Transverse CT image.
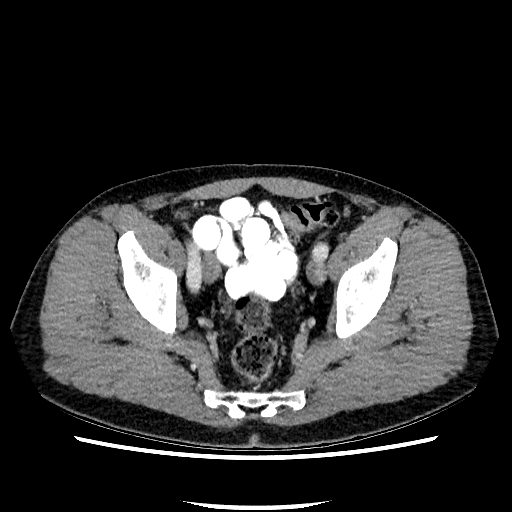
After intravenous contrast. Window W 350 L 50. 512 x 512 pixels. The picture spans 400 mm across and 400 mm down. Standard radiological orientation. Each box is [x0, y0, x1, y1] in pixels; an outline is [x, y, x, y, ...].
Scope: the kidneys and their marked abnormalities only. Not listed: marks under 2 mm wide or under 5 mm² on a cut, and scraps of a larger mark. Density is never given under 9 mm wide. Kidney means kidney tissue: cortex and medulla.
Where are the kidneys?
This slice is roughly 15 cm below the level of the kidneys and shows no kidney.
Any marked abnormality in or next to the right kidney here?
No.
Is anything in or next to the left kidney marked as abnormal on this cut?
No.